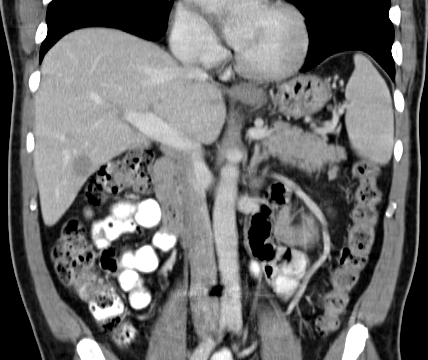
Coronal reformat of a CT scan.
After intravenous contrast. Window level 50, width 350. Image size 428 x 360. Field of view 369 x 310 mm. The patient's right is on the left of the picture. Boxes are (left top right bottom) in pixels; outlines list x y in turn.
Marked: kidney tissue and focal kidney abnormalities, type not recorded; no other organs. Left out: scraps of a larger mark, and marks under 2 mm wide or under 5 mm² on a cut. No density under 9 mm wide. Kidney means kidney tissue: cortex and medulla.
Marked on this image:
The right kidney is not seen on this cut. Left kidney tissue: outline (305 218 309 218 315 226 316 241 311 247 305 247 304 246 305 242 302 238 302 231 304 227 304 219).
The left kidney shows no marked abnormality here.